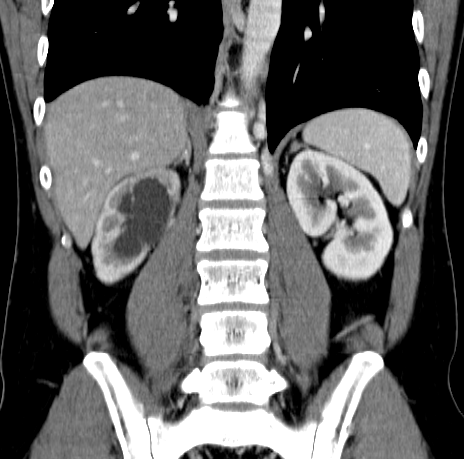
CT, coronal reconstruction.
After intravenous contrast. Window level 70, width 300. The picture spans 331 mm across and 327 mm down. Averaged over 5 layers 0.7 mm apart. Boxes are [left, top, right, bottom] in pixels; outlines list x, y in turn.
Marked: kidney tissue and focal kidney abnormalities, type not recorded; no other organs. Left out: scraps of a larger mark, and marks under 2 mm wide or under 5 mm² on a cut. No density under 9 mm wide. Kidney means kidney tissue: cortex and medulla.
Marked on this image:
Right kidney tissue: [89, 166, 181, 286]. The left renal parenchyma is at [285, 147, 395, 282].
No lesion is recorded in either kidney on this cut.